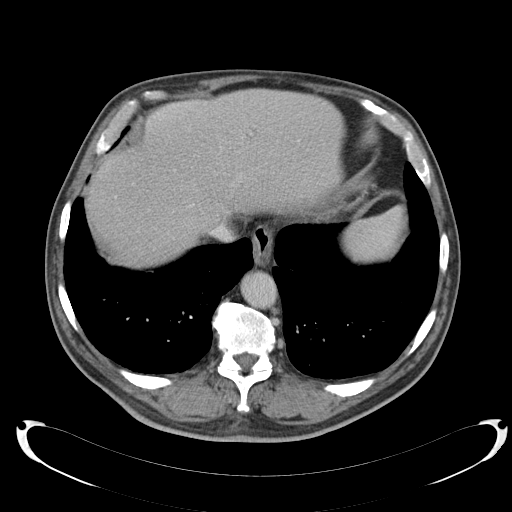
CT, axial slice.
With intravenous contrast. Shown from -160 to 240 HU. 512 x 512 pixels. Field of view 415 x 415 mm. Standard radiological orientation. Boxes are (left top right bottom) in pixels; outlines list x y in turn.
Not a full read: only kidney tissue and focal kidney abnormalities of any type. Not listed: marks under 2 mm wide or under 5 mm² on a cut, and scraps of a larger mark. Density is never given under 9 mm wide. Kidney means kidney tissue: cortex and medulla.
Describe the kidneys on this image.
This slice is about 7 cm above the level of the kidneys and shows no kidney.